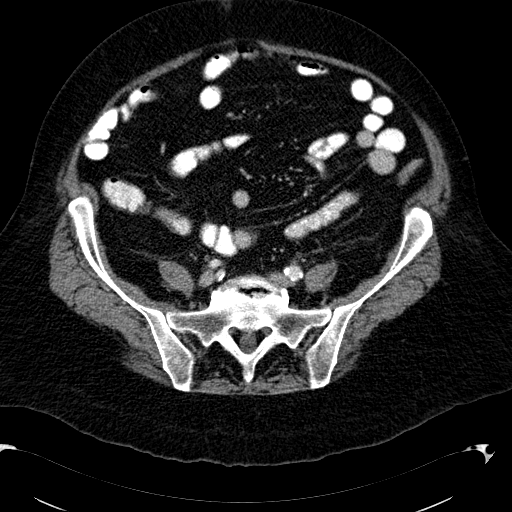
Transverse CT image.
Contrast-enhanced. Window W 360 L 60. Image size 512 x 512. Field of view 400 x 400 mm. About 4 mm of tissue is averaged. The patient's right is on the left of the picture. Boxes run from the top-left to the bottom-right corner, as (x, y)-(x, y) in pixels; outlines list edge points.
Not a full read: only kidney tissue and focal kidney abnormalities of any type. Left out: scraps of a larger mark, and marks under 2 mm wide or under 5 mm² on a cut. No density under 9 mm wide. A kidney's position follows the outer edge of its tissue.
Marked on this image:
This slice is roughly 6 cm below the level of the kidneys and shows no kidney.